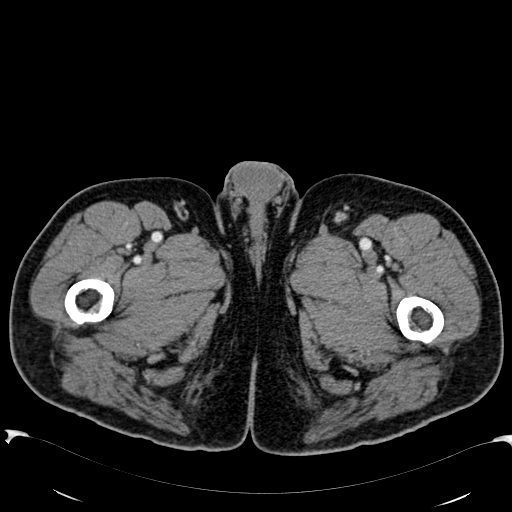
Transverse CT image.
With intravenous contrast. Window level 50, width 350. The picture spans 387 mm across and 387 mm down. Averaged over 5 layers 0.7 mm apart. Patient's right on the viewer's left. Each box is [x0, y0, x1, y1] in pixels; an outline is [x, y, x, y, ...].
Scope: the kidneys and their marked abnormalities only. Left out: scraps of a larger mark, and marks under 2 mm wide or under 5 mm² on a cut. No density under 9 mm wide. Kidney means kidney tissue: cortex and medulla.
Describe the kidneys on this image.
This slice is roughly 27 cm below the level of the kidneys and shows no kidney.